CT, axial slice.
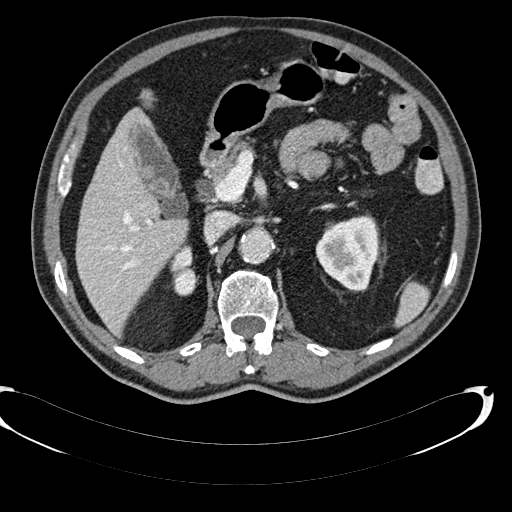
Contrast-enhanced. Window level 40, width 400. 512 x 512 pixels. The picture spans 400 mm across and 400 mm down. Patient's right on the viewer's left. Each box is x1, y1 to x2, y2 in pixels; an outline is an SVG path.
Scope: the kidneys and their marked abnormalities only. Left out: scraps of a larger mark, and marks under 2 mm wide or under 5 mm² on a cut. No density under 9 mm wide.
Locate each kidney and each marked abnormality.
The right kidney is not seen on this cut. Left kidney x1=314 y1=214 x2=381 y2=293, cut through its upper pole.